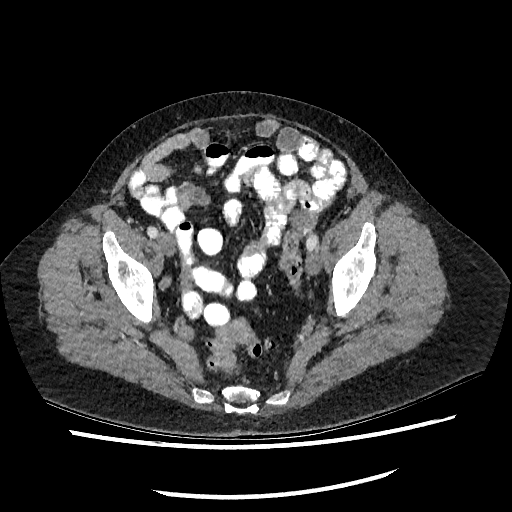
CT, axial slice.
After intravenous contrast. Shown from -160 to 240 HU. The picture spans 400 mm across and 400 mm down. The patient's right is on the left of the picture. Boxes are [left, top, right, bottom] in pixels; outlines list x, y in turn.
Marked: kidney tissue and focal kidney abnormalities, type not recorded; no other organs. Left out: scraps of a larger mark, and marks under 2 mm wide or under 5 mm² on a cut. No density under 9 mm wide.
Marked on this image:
This slice is about 10 cm below the level of the kidneys and shows no kidney.